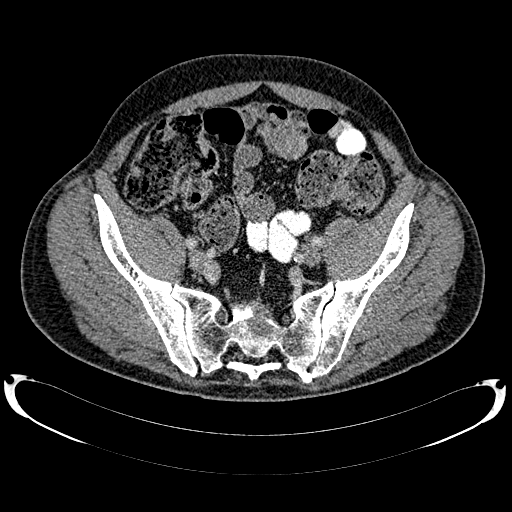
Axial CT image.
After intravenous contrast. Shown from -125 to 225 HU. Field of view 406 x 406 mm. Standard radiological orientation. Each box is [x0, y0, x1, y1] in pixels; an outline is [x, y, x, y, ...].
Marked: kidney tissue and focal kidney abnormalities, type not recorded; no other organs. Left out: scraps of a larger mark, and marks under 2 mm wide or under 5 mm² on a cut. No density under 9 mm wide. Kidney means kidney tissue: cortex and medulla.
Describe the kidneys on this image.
The slice lies below the level of the kidneys, by roughly 10 cm; no kidney tissue is cut.